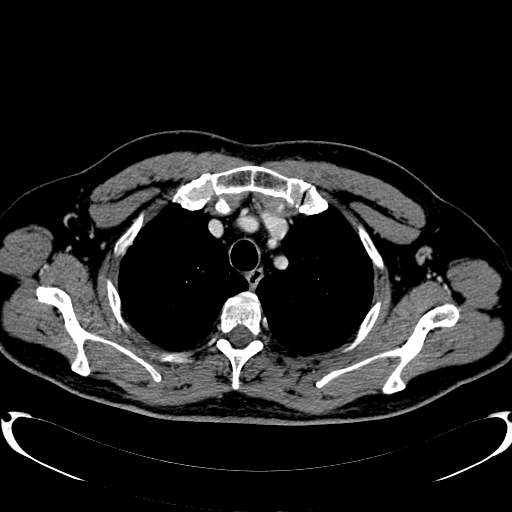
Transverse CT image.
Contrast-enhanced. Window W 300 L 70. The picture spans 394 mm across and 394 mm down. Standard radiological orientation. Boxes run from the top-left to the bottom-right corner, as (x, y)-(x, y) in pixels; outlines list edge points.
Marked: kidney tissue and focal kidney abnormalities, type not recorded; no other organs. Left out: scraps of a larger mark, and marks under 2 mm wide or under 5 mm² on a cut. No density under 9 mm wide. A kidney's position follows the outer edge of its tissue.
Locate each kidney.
No kidney is on this slice, which lies about 22 cm above the level of the kidneys.
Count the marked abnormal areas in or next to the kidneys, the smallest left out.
None.